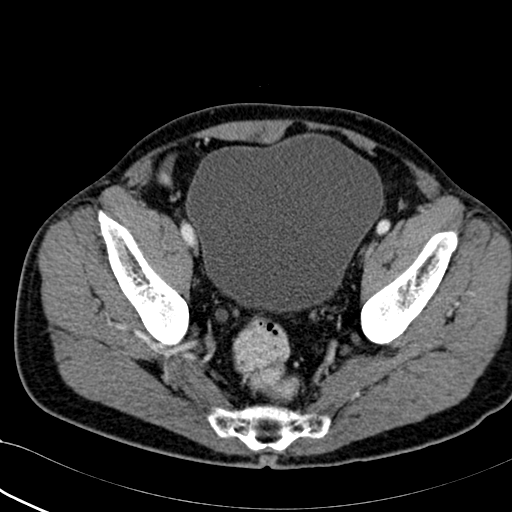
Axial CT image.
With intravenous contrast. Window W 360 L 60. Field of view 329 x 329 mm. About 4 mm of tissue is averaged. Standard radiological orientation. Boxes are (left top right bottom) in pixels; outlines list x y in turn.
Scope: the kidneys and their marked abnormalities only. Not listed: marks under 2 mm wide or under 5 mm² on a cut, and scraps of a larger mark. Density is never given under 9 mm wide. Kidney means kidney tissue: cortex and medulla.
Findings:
No kidney is on this slice, which lies about 13 cm below the level of the kidney.